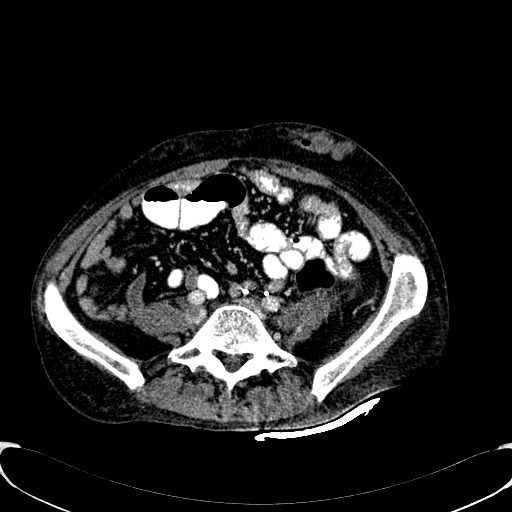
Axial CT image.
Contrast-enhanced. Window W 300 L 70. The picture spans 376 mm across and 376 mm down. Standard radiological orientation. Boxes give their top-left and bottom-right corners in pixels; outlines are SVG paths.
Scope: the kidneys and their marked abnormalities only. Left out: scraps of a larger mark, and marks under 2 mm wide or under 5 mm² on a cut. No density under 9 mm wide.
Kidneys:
No kidney is on this slice, which lies about 5 cm below the level of the kidneys.